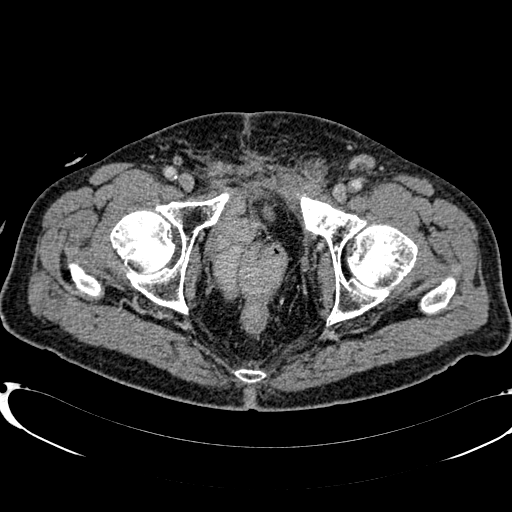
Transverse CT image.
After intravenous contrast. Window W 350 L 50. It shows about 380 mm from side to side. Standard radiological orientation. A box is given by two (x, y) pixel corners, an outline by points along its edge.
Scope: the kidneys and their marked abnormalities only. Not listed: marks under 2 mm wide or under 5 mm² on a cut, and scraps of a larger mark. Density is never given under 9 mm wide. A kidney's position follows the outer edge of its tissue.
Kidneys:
The slice lies below the level of the kidney, by about 15 cm; no kidney tissue is cut.